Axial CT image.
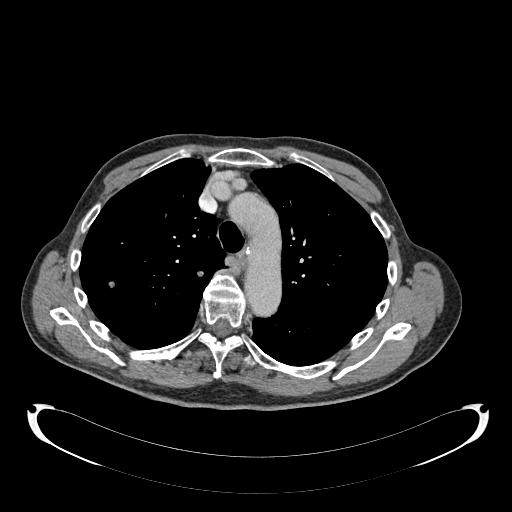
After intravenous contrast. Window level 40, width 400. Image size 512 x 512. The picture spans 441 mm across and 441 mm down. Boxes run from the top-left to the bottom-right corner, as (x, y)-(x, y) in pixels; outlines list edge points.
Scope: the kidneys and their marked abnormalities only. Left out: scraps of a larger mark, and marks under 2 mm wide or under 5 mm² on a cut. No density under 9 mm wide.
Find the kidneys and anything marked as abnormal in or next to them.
The slice lies above the level of the kidneys, by about 18 cm; no kidney tissue is cut.